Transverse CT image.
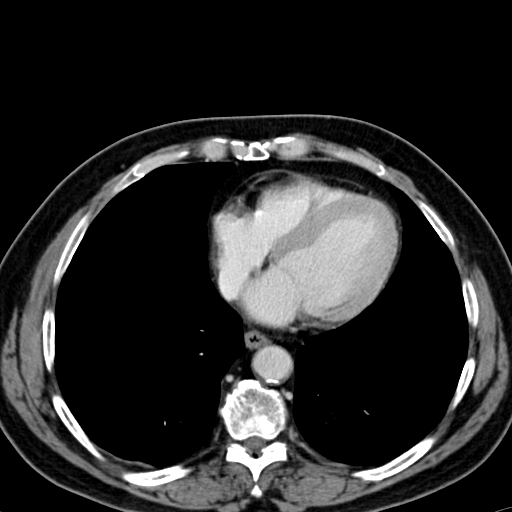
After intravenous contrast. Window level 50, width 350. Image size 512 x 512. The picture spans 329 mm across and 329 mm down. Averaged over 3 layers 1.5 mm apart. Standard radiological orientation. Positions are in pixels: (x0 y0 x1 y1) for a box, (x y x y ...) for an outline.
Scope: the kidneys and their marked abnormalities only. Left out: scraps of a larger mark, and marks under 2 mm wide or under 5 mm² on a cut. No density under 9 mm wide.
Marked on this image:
The slice lies above the level of the kidneys, by roughly 6 cm; no kidney tissue is cut.